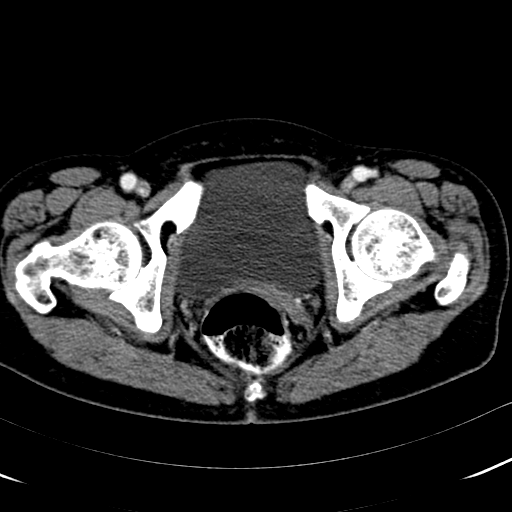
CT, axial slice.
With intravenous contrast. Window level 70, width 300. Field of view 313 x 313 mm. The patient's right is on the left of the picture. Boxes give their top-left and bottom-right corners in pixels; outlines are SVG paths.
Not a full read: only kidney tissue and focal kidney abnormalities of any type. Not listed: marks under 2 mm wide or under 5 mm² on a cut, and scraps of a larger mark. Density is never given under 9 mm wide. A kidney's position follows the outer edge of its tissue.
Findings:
The slice lies below the level of the kidneys, by about 18 cm; no kidney tissue is cut.